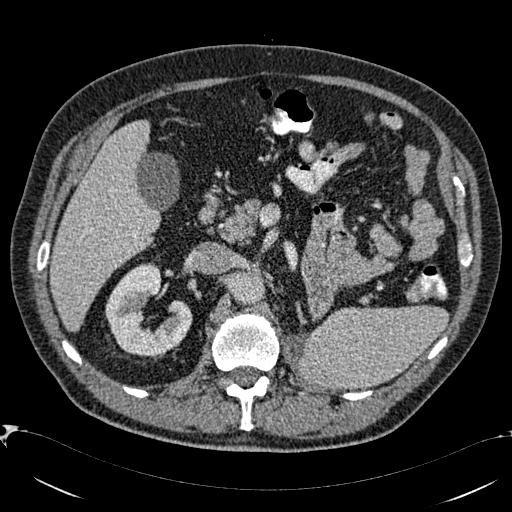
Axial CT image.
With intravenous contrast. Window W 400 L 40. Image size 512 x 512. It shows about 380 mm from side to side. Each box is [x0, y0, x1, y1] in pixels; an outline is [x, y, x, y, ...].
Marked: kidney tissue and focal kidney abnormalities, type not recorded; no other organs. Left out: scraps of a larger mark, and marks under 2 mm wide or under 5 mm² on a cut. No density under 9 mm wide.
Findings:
Right kidney tissue: [104, 263, 193, 359]. The left kidney is absent.
No focal abnormality is recorded in the right kidney on this cut.